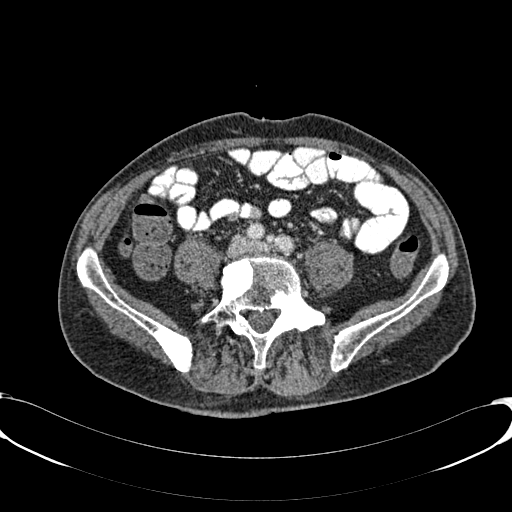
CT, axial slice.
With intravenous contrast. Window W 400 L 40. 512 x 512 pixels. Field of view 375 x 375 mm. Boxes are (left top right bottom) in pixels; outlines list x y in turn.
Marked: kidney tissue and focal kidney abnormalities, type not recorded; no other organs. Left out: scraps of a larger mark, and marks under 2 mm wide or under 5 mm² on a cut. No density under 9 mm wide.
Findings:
The slice lies below the level of the kidneys, by roughly 5 cm; no kidney tissue is cut.